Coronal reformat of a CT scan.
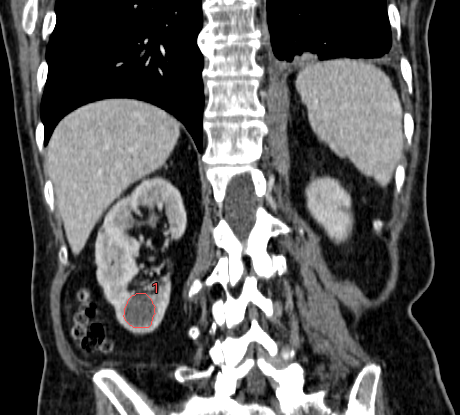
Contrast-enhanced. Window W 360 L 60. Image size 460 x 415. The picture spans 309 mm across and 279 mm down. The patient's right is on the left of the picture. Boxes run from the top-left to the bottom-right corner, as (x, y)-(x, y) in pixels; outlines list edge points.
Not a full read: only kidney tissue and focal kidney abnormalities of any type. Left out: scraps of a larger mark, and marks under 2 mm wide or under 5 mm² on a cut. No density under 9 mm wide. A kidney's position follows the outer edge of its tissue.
Right kidney tissue: outline (145, 179) (167, 179) (175, 186) (184, 203) (187, 223) (184, 232) (177, 239) (172, 236) (169, 220) (167, 218) (166, 213) (163, 210) (149, 211) (147, 208) (139, 208) (137, 212) (133, 212) (131, 214) (132, 223) (129, 233) (134, 242) (138, 246) (134, 253) (133, 277) (129, 282) (128, 287) (128, 289) (132, 291) (132, 297) (126, 309) (125, 315) (127, 320) (134, 326) (148, 326) (150, 324) (151, 317) (154, 313) (153, 307) (147, 294) (149, 292) (154, 291) (151, 288) (156, 290) (160, 281) (164, 278) (169, 280) (171, 286) (171, 295) (163, 319) (152, 333) (149, 333) (147, 335) (137, 335) (135, 333) (132, 333) (119, 321) (111, 303) (105, 295) (105, 292) (97, 278) (96, 241) (98, 233) (104, 230) (102, 228) (103, 223) (113, 206) (124, 197) (133, 192) (137, 186) (142, 183). Left kidney tissue: outline (314, 176) (326, 176) (337, 181) (351, 197) (353, 229) (348, 239) (331, 238) (331, 236) (316, 223) (307, 205) (306, 199) (307, 186) (312, 177).
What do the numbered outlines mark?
1. 22 x 19 mm abnormality of the right kidney, lower pole, average density 25 HU, darker than the nearby kidney tissue (about 120 HU).
Marked but not outlined on the picture:
Abnormality of the left kidney, at (342, 207)-(348, 213); seen only at its margin on this cut.